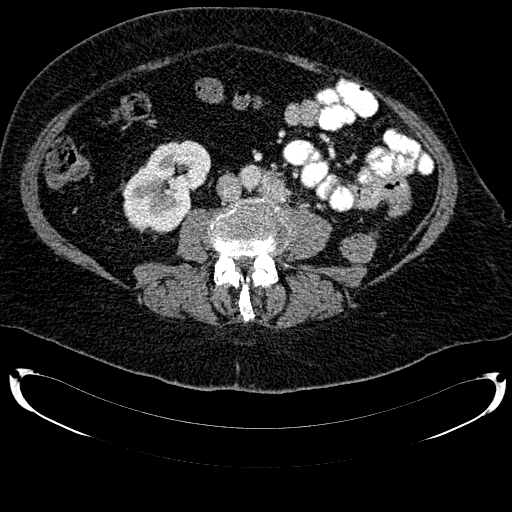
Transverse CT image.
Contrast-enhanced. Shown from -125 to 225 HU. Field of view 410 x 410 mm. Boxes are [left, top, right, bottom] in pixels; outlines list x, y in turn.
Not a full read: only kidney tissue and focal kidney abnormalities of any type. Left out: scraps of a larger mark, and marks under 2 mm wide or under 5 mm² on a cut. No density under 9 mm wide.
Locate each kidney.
The right renal parenchyma is at [123, 141, 212, 232]. The left renal fossa holds no kidney.
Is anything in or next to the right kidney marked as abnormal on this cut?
No. The right kidney shows no marked abnormality here.
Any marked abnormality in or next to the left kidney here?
No.